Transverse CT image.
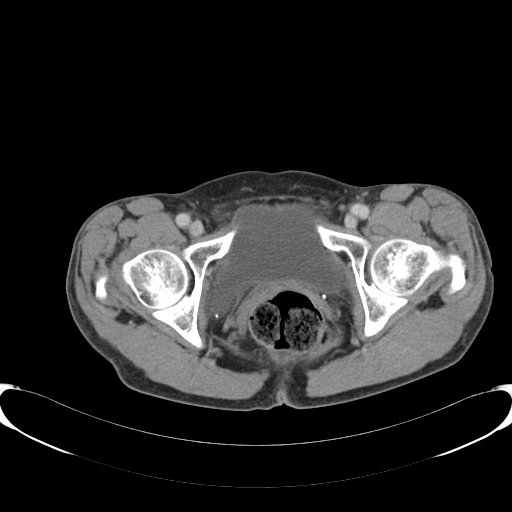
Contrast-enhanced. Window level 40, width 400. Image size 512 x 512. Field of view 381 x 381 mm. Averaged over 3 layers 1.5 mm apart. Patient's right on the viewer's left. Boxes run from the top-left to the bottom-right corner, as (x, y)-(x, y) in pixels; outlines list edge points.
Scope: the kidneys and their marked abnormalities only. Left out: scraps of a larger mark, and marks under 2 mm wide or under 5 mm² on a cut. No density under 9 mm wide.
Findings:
This slice is about 14 cm below the level of the kidneys and shows no kidney.